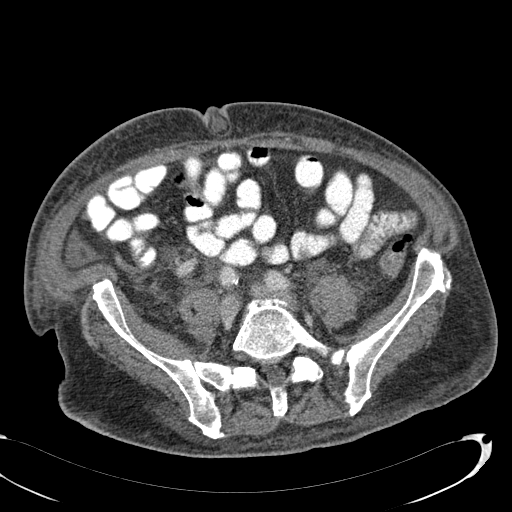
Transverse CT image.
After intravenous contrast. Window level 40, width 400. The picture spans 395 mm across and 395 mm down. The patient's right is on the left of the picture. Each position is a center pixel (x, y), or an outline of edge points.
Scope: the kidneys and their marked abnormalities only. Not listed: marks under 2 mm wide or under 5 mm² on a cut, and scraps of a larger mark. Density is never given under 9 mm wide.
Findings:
This slice is less than 3 cm below the level of the kidneys and shows no kidney.